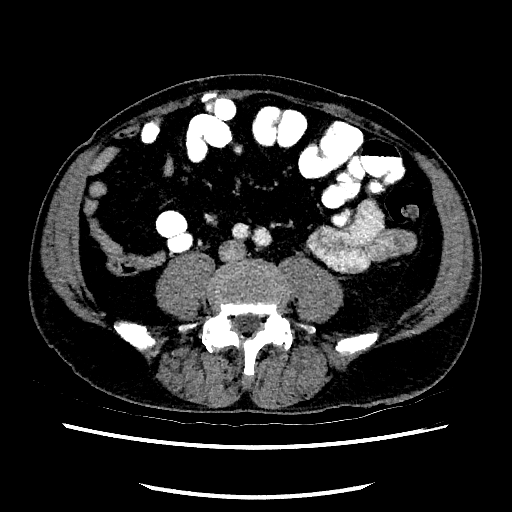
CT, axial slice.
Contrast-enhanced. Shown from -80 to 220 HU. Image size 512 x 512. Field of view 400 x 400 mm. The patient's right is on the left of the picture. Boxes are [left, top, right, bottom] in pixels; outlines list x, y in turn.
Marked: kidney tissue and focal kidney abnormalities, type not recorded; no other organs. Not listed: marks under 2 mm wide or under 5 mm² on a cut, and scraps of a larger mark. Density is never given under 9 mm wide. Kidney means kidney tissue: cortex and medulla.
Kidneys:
No kidney is on this slice, which lies roughly 3 cm below the level of the kidneys.